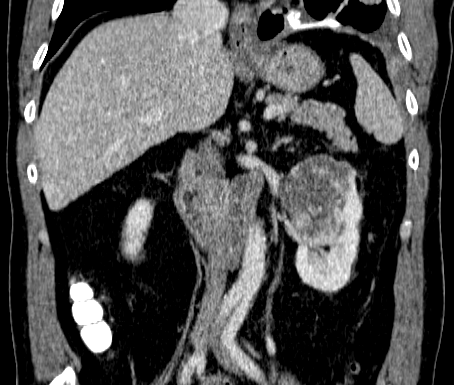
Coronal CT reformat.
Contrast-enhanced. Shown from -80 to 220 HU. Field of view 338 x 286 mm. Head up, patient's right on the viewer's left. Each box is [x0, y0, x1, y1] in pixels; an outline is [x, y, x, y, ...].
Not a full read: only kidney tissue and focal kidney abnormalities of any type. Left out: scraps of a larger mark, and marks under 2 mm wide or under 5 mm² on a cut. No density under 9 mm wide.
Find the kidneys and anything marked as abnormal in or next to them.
The right renal parenchyma is at [120, 198, 153, 260]. Left kidney tissue: outline [354, 188, 362, 208, 362, 214, 358, 248, 355, 255, 355, 260, 350, 269, 351, 276, 339, 292, 321, 292, 309, 286, 300, 276, 297, 270, 296, 256, 299, 244, 294, 240, 291, 235, 292, 229, 286, 218, 284, 210, 287, 211, 292, 220, 296, 228, 296, 232, 306, 244, 312, 244, 318, 250, 320, 248, 325, 248, 325, 250, 328, 253, 328, 246, 336, 242, 337, 235, 341, 232, 341, 228, 344, 226, 344, 221, 338, 217, 346, 210, 348, 204, 351, 202, 349, 194, 353, 192].
Abnormality of the left kidney, medial part, 69 by 60 mm, outline [320, 153, 332, 155, 339, 161, 346, 161, 353, 169, 356, 170, 355, 177, 353, 179, 356, 187, 353, 193, 349, 195, 351, 203, 348, 205, 346, 209, 347, 211, 339, 216, 343, 218, 345, 222, 344, 227, 341, 230, 341, 233, 338, 235, 336, 243, 331, 246, 315, 246, 313, 244, 305, 244, 302, 239, 295, 233, 296, 229, 293, 227, 294, 225, 292, 221, 280, 204, 279, 195, 277, 193, 282, 180, 286, 178, 286, 174, 291, 167, 310, 155, 318, 155]; average density 60 HU, hypodense to the adjacent parenchyma (150 HU).
The right kidney shows no marked abnormality here.